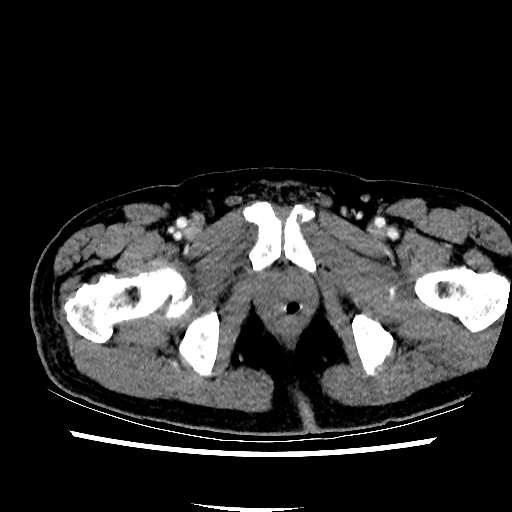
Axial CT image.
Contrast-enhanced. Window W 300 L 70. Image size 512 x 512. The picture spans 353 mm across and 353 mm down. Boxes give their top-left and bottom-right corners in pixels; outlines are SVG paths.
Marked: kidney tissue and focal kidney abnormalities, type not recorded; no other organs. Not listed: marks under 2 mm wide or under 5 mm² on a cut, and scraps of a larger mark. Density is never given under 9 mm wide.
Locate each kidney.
No kidney is on this slice, which lies about 21 cm below the level of the kidneys.
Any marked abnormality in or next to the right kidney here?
No.
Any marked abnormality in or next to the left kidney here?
No.